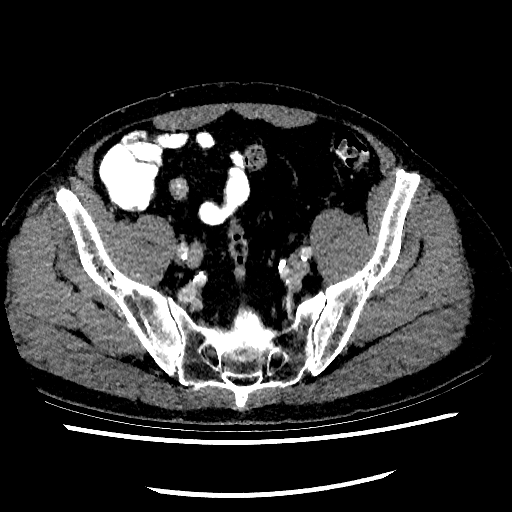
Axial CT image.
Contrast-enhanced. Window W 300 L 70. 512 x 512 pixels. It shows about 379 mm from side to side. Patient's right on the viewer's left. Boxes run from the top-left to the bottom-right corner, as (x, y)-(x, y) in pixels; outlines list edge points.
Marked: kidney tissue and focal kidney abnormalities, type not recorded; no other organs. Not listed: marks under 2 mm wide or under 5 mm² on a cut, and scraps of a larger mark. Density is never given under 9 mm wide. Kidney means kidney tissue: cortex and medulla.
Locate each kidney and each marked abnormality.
This slice is about 12 cm below the level of the kidneys and shows no kidney.